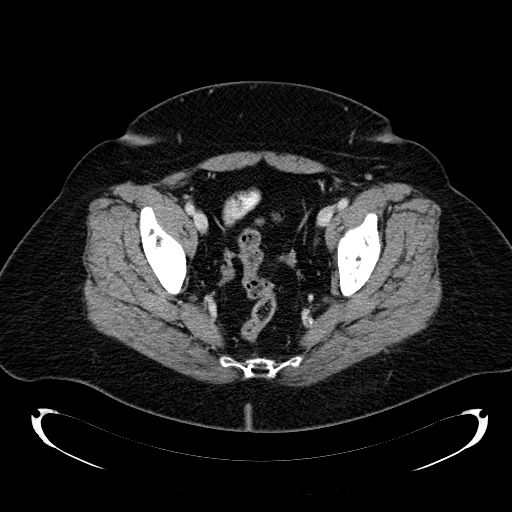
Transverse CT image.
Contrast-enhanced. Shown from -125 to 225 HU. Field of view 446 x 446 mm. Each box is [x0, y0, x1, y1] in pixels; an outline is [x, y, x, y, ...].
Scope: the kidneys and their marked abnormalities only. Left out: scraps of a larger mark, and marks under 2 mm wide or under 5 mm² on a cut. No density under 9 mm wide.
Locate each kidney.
This slice is about 12 cm below the level of the kidneys and shows no kidney.
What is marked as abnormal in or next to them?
None.